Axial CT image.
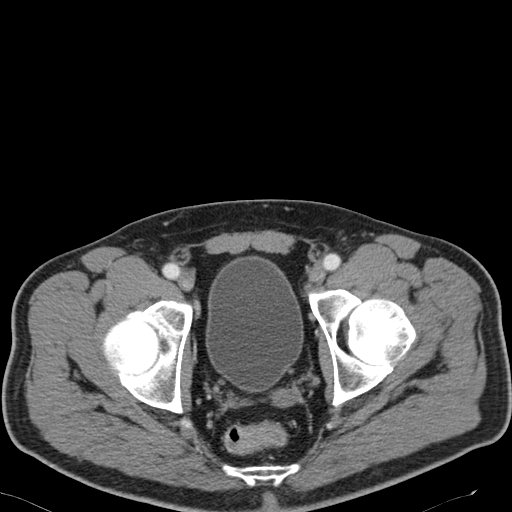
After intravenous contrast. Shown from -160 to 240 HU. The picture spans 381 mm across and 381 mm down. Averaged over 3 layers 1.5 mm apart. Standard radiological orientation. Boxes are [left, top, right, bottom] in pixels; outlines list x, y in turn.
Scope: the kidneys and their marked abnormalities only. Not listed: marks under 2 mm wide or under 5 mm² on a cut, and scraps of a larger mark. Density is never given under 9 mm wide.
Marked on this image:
This slice is roughly 18 cm below the level of the kidneys and shows no kidney.